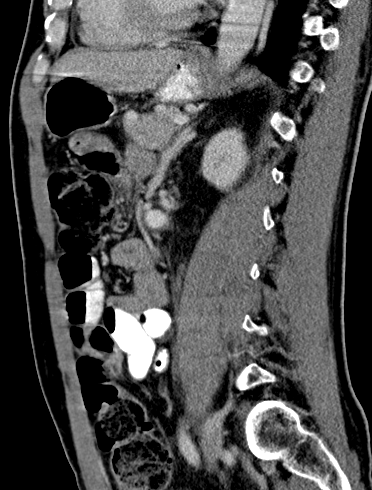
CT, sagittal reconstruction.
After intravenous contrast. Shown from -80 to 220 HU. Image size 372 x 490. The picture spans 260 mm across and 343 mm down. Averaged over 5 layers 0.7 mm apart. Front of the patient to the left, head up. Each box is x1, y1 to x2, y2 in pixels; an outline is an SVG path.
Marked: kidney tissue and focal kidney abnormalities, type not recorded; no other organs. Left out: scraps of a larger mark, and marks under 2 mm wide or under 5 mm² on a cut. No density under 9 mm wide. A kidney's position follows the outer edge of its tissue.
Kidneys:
The left renal parenchyma is at x1=199 y1=126 x2=249 y2=194.
No abnormality is recorded in the left kidney on this cut.